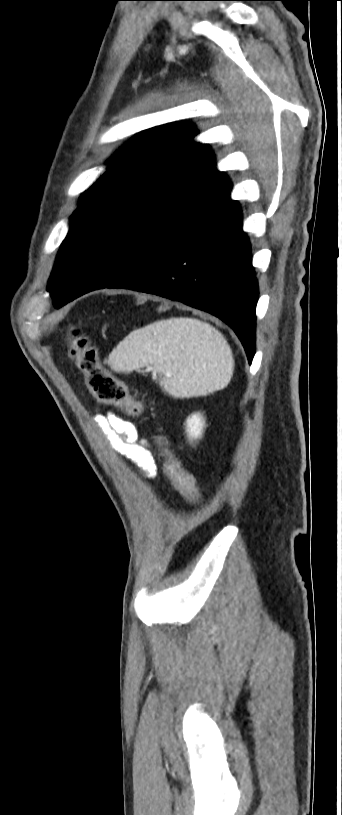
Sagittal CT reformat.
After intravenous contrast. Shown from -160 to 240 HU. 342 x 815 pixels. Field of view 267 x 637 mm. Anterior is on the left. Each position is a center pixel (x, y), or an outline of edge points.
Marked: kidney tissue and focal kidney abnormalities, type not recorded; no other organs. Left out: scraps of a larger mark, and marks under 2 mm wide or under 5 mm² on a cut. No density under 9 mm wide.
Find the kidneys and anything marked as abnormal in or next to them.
Left kidney tissue: outline (192, 413) (202, 413) (207, 419) (204, 427) (204, 435) (198, 442) (194, 442) (188, 438) (188, 434) (185, 425) (186, 419).
The left kidney shows no marked focal lesion here.